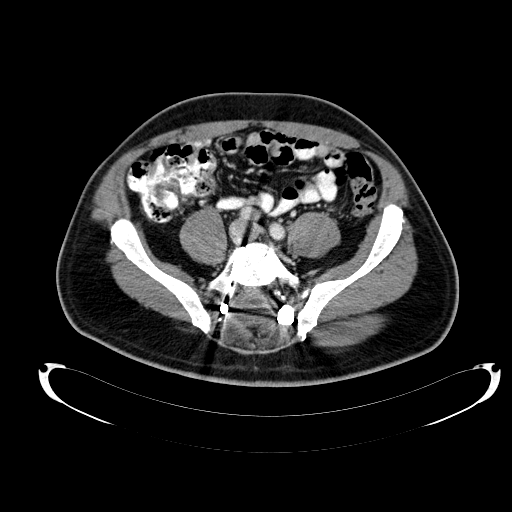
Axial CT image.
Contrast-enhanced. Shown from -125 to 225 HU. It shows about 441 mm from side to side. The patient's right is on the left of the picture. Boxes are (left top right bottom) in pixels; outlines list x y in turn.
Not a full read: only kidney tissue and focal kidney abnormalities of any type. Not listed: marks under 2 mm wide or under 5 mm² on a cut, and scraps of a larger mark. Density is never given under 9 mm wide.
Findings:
The slice lies below the level of the kidneys, by about 6 cm; no kidney tissue is cut.